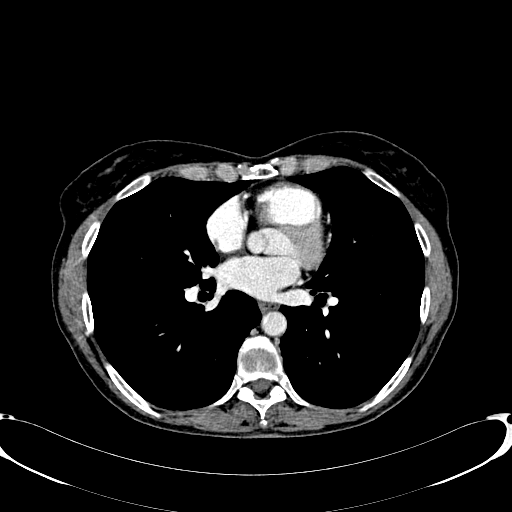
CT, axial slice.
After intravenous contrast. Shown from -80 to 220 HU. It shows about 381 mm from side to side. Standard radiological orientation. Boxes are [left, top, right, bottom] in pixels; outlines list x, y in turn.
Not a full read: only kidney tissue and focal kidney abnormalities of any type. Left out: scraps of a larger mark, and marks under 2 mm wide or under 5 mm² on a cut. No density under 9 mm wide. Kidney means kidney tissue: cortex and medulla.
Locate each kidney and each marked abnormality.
No kidney is on this slice, which lies about 11 cm above the level of the kidneys.